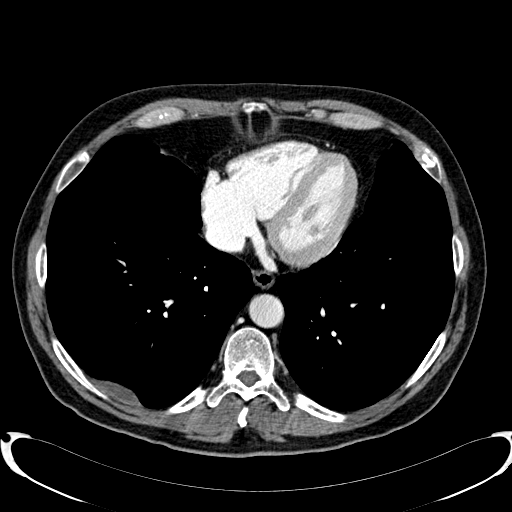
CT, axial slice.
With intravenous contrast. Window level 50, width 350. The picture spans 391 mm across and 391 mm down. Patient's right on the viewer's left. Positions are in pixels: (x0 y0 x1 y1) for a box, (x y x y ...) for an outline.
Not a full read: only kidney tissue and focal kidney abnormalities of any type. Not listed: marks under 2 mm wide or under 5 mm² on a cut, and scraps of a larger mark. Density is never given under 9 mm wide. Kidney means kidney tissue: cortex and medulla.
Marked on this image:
No kidney is on this slice, which lies roughly 10 cm above the level of the kidney.